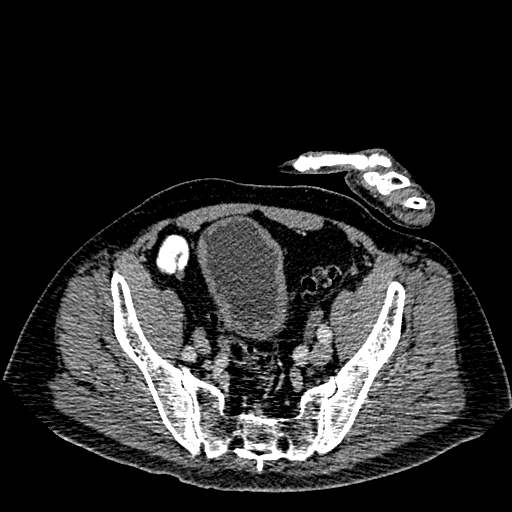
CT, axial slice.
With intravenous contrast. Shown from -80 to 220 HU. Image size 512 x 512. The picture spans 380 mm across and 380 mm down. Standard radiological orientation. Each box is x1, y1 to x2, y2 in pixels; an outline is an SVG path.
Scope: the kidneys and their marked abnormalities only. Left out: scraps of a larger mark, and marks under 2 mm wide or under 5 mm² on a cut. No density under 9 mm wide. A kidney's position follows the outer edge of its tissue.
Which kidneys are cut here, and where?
This slice is about 9 cm below the level of the kidney and shows no kidney.
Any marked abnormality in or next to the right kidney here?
No.
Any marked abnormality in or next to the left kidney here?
No.